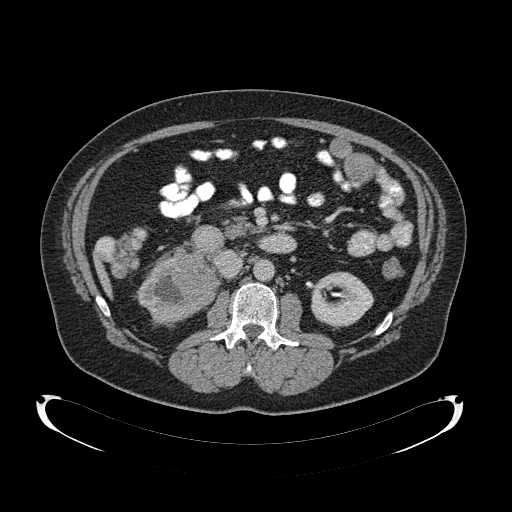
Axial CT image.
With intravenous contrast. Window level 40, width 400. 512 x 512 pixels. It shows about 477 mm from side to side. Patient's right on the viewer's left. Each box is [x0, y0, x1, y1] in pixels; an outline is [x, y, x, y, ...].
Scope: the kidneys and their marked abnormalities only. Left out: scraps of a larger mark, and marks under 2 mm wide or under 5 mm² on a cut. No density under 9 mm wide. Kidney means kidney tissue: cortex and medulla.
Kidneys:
Right kidney tissue: in two parts, outline [178, 252, 183, 252, 184, 255, 182, 256, 186, 257, 183, 262, 183, 273, 179, 281, 179, 286, 181, 291, 186, 295, 187, 298, 191, 299, 193, 302, 201, 307, 183, 322, 157, 322, 156, 319, 140, 304, 140, 288, 142, 288, 142, 285, 155, 269] and [211, 271, 222, 291]. The left renal parenchyma is at [310, 271, 375, 328].
[{"finding": "lesion", "kidney": "right", "site": "medial part", "size": "5.2 x 3.4 cm", "density": "average density 65 HU, close to the kidney tissue beside it (about 60 HU)", "location": "outline [191, 254, 196, 254, 198, 256, 196, 257, 197, 257, 201, 257, 208, 267, 213, 271, 215, 297, 206, 306, 199, 306, 192, 302, 190, 299, 186, 298, 186, 296, 181, 292, 179, 287, 179, 280, 183, 272, 183, 261, 186, 259, 182, 255]"}]
The left kidney shows no marked lesion here.